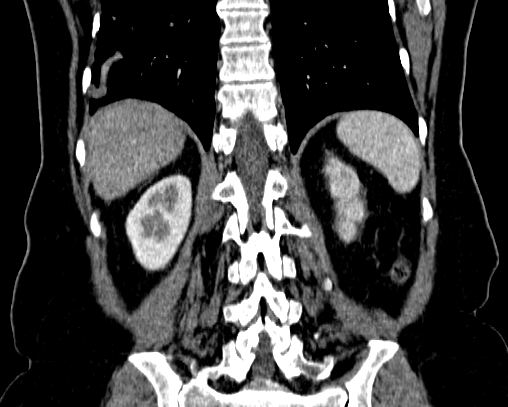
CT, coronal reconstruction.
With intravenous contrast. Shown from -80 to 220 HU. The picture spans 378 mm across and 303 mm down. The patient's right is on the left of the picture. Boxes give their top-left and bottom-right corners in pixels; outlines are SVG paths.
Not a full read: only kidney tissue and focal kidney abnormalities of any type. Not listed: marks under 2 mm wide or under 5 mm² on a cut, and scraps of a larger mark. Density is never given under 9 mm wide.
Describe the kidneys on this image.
The right renal parenchyma is at x1=123 y1=171 x2=194 y2=272. Left kidney x1=321 y1=153 x2=369 y2=245.
No focal abnormality is marked in either kidney on this image.